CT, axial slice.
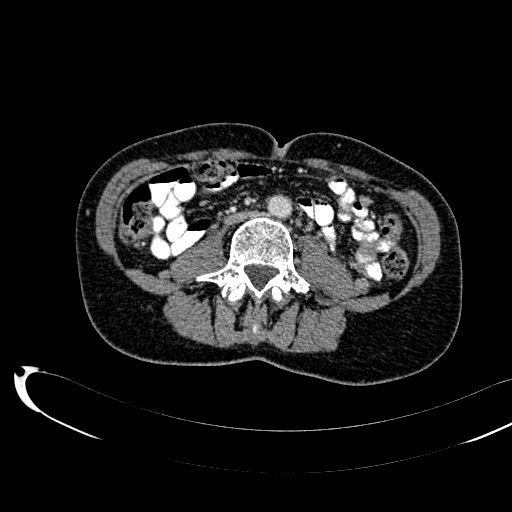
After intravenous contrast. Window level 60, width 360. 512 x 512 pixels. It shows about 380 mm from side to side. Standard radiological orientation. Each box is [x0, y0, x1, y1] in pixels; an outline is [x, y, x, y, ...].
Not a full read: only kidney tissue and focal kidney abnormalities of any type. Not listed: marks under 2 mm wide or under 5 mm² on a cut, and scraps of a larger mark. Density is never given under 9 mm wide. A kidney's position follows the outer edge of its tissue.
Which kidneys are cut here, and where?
This slice is less than 3 cm below the level of the kidneys and shows no kidney.
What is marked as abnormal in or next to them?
None.